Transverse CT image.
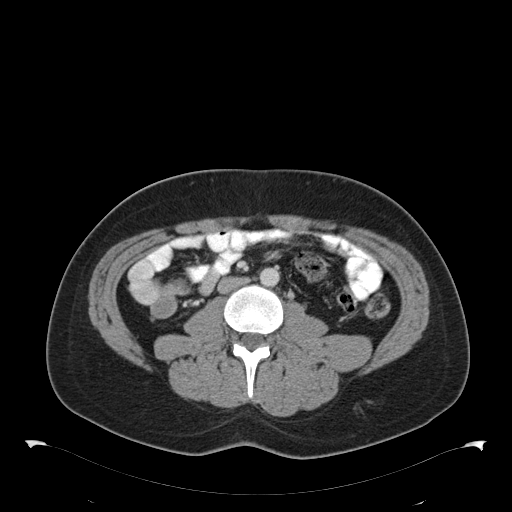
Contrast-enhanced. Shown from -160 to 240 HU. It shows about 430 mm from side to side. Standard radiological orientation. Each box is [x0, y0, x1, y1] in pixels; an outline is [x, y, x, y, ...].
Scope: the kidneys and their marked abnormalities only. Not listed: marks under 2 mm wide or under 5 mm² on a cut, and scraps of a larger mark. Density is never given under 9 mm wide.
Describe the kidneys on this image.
This slice is less than 3 cm below the level of the kidneys and shows no kidney.